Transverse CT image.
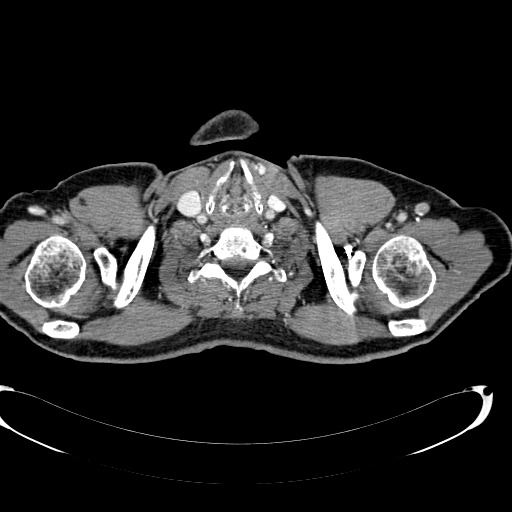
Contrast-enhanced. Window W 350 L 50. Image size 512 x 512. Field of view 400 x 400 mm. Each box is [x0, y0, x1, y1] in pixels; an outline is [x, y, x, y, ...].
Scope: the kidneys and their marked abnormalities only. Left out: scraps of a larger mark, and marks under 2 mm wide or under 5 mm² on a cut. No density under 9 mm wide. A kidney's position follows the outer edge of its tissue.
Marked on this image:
The slice lies above the level of the kidney, by about 31 cm; no kidney tissue is cut.